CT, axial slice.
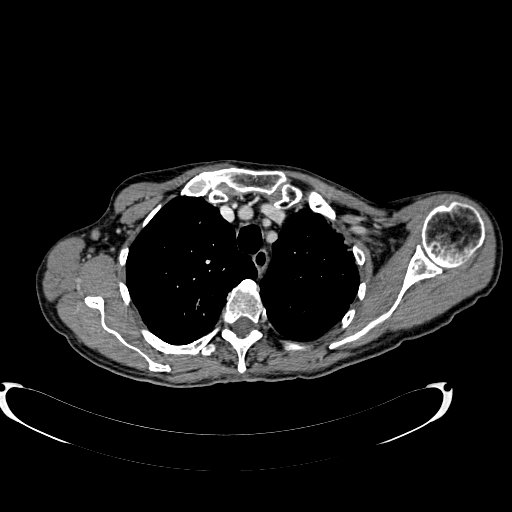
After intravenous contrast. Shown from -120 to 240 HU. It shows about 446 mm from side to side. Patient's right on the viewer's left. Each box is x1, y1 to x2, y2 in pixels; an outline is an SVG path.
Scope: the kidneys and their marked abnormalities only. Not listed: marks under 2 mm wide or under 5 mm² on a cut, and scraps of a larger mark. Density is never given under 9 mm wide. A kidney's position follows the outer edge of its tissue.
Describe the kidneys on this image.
This slice is about 24 cm above the level of the kidneys and shows no kidney.